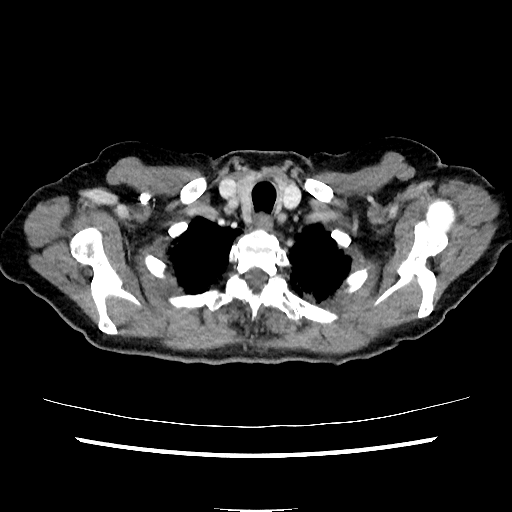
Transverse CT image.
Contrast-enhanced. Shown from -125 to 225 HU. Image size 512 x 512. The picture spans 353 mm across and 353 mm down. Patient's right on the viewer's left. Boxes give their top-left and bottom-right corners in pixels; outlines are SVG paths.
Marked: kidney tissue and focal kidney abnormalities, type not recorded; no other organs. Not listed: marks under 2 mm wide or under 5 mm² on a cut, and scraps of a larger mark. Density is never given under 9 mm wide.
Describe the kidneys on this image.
No kidney is on this slice, which lies about 24 cm above the level of the kidneys.